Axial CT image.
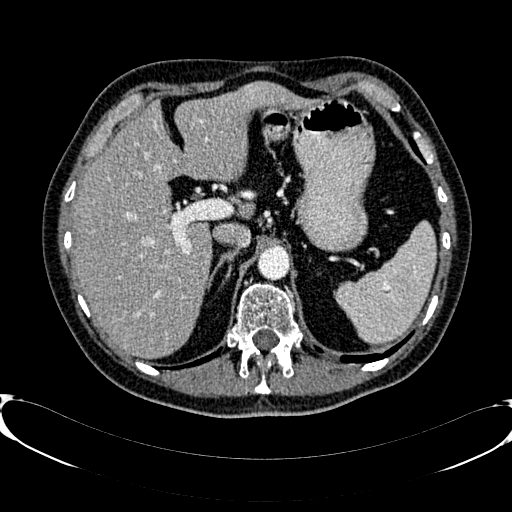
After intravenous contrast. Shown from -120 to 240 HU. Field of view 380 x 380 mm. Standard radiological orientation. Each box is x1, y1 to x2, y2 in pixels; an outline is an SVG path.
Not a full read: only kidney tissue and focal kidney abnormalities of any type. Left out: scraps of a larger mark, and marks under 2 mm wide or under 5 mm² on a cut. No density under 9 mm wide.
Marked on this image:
No kidney is on this slice, which lies less than 3 cm above the level of the kidneys.